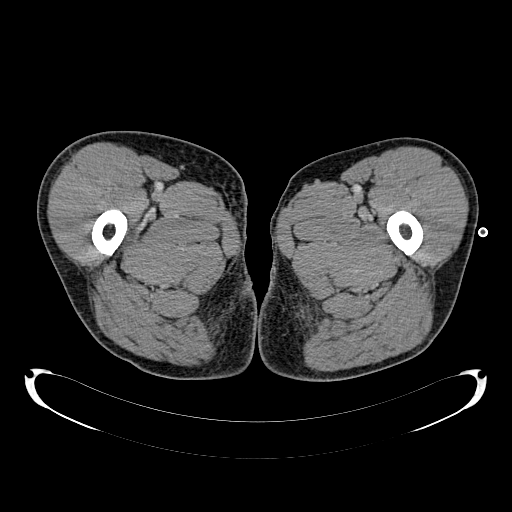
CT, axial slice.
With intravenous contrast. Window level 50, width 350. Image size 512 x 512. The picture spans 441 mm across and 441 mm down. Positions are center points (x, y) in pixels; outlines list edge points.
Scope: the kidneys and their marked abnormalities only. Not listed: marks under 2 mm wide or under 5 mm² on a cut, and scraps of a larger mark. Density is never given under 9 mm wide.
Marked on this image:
The slice lies below the level of the kidneys, by roughly 25 cm; no kidney tissue is cut.